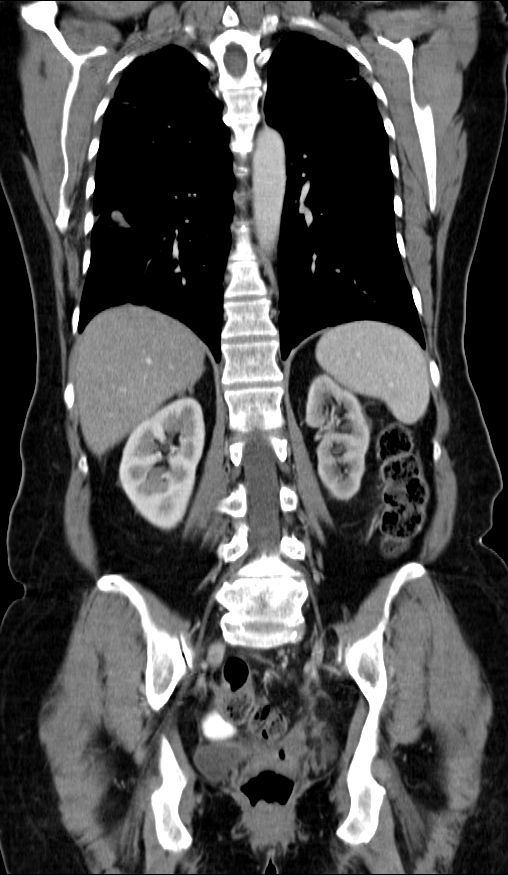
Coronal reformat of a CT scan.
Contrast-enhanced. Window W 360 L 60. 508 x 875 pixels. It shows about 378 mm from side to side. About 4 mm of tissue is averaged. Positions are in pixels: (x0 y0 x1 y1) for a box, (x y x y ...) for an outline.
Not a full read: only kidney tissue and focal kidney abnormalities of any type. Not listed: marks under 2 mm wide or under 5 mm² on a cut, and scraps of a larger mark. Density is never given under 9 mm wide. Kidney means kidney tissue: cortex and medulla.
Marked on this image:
Right kidney (117 395 207 531). Left kidney tissue: (304 372 373 504).
No focal abnormality is marked in either kidney on this image.